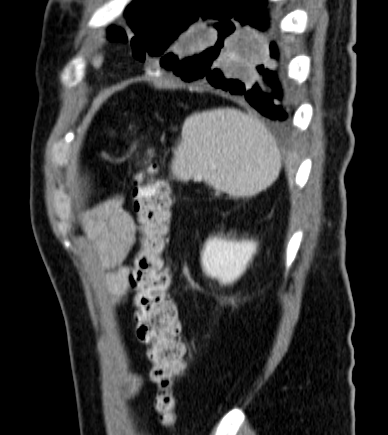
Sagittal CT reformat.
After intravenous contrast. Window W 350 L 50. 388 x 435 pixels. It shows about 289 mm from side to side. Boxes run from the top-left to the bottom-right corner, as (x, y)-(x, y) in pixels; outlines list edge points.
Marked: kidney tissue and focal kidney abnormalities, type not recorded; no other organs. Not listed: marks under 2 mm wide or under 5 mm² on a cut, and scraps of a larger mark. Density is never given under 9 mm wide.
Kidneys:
The left renal parenchyma is at (199, 234)-(258, 287).
The left kidney shows no marked focal abnormality here.